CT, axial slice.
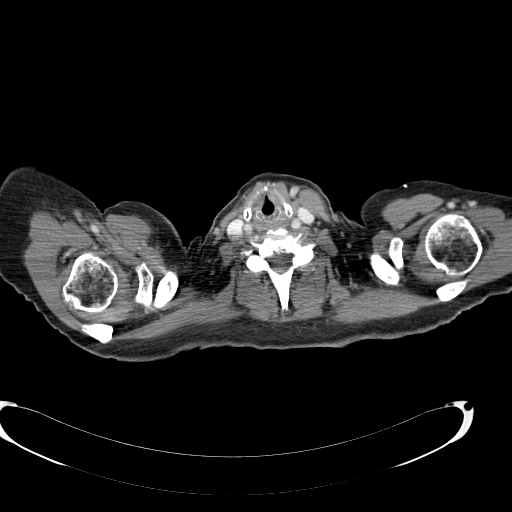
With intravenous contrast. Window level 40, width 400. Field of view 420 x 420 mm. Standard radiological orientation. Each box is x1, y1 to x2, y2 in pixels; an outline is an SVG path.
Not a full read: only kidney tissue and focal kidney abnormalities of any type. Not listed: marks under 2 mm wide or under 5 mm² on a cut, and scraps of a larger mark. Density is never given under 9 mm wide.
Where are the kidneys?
No kidney is on this slice, which lies about 27 cm above the level of the kidneys.
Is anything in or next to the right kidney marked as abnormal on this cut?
No.
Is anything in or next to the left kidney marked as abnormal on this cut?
No.